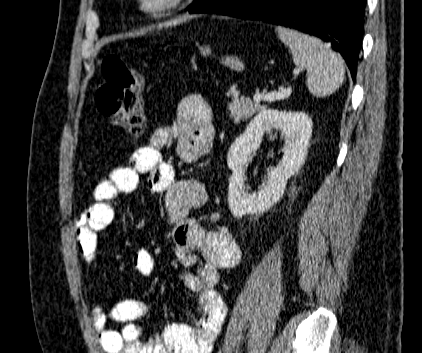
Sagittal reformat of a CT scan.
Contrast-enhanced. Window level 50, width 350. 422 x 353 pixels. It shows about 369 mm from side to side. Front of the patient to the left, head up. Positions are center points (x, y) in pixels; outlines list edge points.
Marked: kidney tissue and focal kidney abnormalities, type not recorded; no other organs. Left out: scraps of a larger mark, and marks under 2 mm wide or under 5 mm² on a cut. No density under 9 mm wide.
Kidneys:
Left kidney tissue: outline (262, 110) (300, 111) (310, 118) (312, 122) (312, 132) (306, 150) (307, 154) (303, 163) (291, 176) (287, 187) (281, 193) (274, 204) (263, 211) (258, 211) (256, 213) (247, 213) (239, 216) (235, 214) (229, 207) (229, 182) (232, 173) (228, 166) (229, 151) (236, 139) (245, 131) (252, 120).
No focal abnormality is marked in the left kidney on this image.